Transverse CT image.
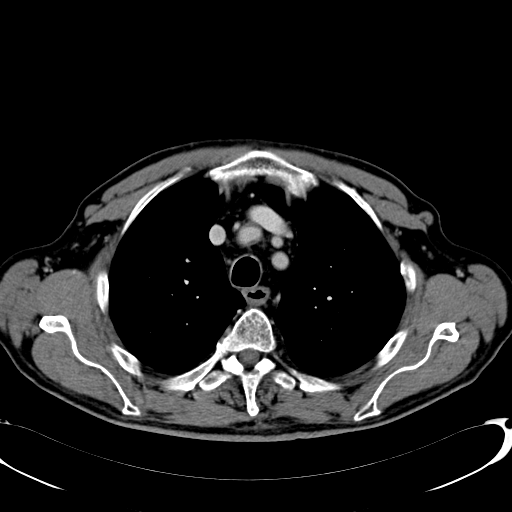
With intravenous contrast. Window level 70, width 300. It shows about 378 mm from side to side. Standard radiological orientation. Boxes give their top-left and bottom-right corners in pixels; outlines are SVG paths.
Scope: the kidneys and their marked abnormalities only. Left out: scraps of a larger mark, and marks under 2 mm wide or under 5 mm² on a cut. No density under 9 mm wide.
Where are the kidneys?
No kidney is on this slice, which lies roughly 25 cm above the level of the kidneys.
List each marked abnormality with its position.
None.